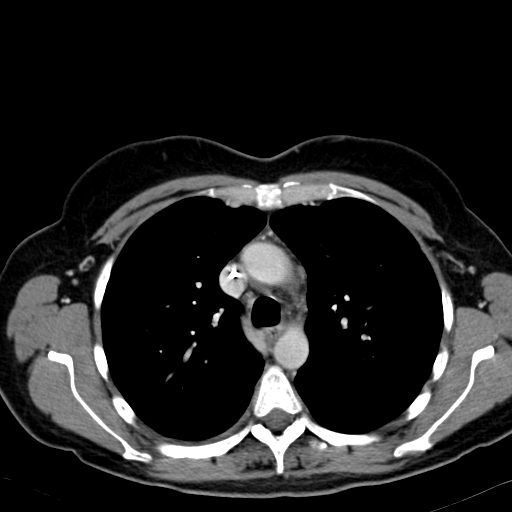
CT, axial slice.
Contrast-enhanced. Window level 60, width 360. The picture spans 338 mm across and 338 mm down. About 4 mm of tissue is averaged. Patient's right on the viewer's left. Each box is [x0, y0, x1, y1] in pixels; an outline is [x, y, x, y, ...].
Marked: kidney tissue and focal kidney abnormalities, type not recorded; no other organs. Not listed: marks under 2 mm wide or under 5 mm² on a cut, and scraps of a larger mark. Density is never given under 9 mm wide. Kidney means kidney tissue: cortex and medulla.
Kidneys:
This slice is about 15 cm above the level of the kidneys and shows no kidney.